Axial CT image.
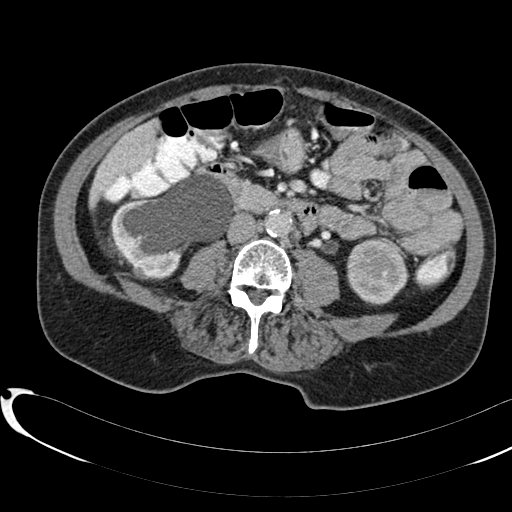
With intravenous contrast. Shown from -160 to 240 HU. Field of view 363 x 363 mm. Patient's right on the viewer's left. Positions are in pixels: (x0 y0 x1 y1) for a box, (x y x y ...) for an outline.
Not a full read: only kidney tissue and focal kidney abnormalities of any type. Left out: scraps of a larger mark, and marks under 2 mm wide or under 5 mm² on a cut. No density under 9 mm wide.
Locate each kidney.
Right kidney tissue: outline (131 201 148 201 138 204 128 216 125 227 127 234 132 239 136 240 140 248 149 256 166 256 176 253 178 266 171 275 164 278 147 278 145 276 144 271 141 268 134 268 118 249 118 247 117 246 115 248 112 234 113 215 115 216 119 209 126 206 126 203 131 203). Left kidney tissue: outline (370 240 385 241 386 243 391 244 393 247 395 247 397 250 401 252 403 260 405 261 406 270 408 271 408 281 406 282 405 286 401 291 396 294 394 298 390 300 388 303 385 303 384 305 372 305 371 303 365 302 355 293 354 290 351 288 350 283 348 282 348 260 350 259 351 252 358 244), at the level of its lower pole.
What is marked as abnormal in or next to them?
- 11 mm focal abnormality of the right kidney, posterior part, at (132 266 148 280).
The left kidney shows no marked focal abnormality here.